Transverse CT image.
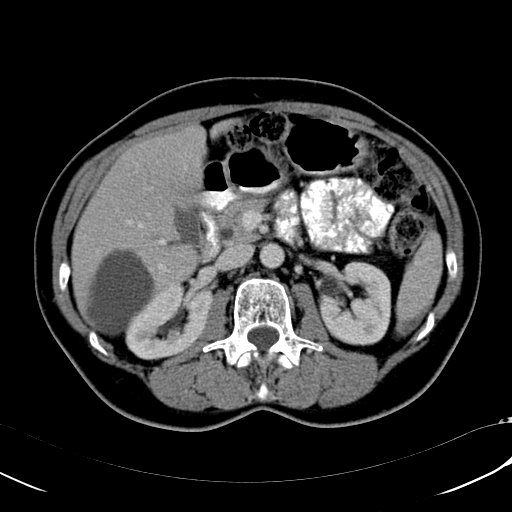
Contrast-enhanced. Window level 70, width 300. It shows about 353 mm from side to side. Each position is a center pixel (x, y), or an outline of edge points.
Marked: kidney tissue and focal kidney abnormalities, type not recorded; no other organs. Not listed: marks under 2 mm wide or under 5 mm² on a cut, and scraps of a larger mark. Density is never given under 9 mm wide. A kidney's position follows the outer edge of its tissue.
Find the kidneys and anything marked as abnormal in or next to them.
Right kidney tissue: outline (179, 285) (183, 288) (181, 305) (178, 310) (178, 311) (180, 312) (160, 328) (157, 336) (162, 339) (171, 329) (179, 329) (185, 323) (186, 318) (190, 315) (189, 311) (187, 309) (189, 300) (199, 292) (209, 292) (211, 293) (212, 302) (210, 305) (209, 314) (202, 331) (198, 338) (189, 347) (175, 355) (160, 357) (157, 359) (139, 358) (129, 349) (127, 342) (127, 334) (131, 323) (140, 312) (164, 290) (172, 286). Left kidney tissue: outline (350, 263) (363, 263) (377, 268) (387, 277) (390, 286) (391, 304) (389, 324) (386, 332) (381, 339) (374, 343) (356, 344) (345, 342) (338, 339) (331, 333) (321, 313) (321, 303) (324, 300) (333, 302) (342, 312) (351, 313) (351, 302) (353, 300) (360, 298) (365, 301) (370, 296) (364, 286) (353, 281) (346, 275) (345, 267) (347, 264); the slice crosses its middle third.
No lesion is recorded in either kidney on this cut.